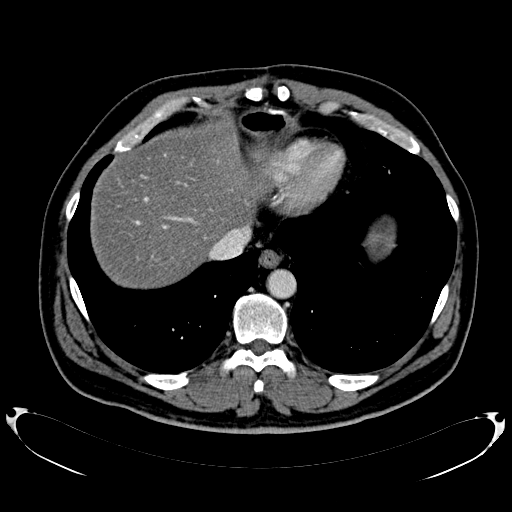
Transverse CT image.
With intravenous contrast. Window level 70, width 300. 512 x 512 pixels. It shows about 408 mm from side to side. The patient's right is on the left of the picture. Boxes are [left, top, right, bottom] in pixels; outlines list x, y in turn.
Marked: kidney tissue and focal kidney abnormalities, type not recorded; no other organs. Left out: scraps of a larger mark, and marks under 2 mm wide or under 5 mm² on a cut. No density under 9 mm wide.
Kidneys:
The slice lies above the level of the kidneys, by roughly 9 cm; no kidney tissue is cut.